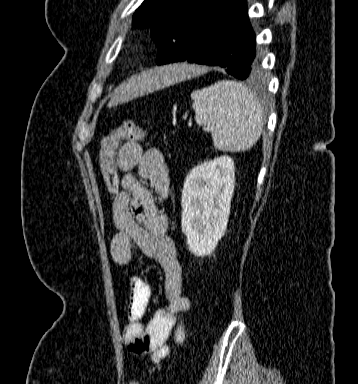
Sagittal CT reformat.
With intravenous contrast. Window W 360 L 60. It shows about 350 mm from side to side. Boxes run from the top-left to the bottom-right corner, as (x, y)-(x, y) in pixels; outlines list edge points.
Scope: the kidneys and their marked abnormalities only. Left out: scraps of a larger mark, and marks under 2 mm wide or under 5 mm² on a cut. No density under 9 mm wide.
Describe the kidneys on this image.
Left kidney tissue: (180, 155)-(236, 259).
No focal abnormality is marked in the left kidney on this image.